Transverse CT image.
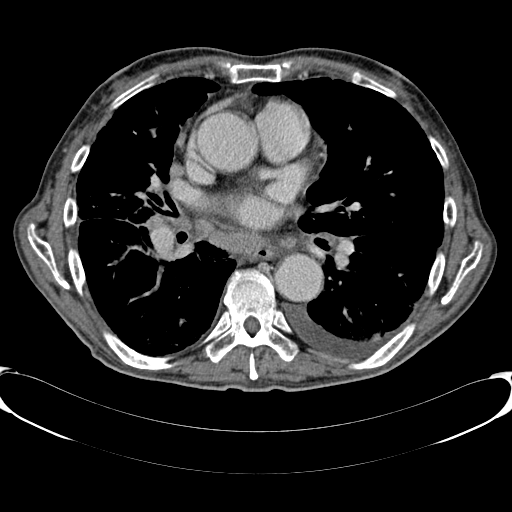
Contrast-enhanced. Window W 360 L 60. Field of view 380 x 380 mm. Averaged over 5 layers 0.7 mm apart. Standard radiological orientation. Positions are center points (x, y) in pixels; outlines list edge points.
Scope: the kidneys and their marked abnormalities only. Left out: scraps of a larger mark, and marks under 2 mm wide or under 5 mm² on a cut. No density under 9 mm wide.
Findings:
The slice lies above the level of the kidneys, by roughly 12 cm; no kidney tissue is cut.